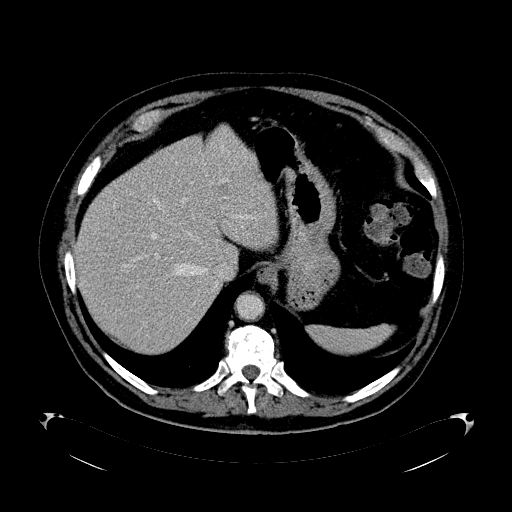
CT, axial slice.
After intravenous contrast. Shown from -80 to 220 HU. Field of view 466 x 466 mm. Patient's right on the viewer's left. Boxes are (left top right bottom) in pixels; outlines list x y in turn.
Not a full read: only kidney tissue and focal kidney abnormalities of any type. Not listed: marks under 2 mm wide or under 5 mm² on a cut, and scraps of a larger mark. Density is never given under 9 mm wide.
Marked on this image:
This slice is about 7 cm above the level of the kidneys and shows no kidney.